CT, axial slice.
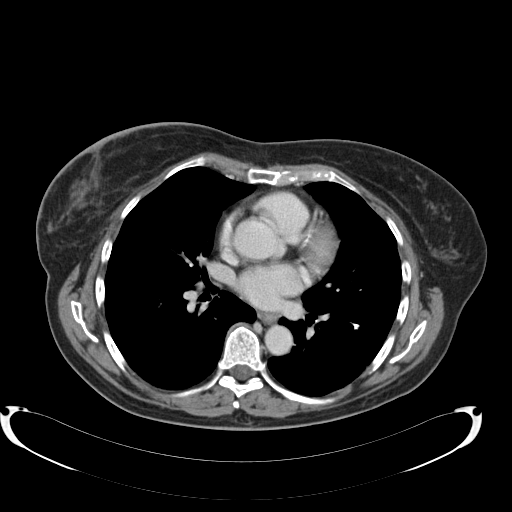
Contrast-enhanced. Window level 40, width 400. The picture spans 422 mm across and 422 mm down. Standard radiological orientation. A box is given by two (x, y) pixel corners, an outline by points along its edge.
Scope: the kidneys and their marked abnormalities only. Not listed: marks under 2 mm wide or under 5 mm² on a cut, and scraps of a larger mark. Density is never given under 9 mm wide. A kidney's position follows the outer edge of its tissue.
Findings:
No kidney is on this slice, which lies about 11 cm above the level of the kidneys.